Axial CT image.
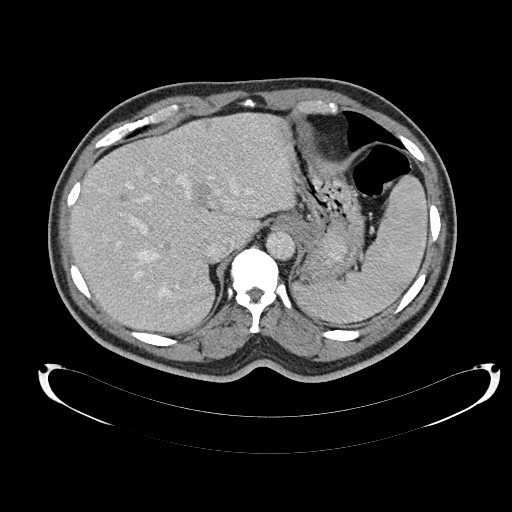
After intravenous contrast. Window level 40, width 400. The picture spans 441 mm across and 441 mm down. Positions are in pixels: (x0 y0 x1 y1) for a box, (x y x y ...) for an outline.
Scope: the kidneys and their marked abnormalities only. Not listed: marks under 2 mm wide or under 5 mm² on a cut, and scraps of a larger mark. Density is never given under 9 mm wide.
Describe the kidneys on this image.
No kidney is on this slice, which lies less than 3 cm above the level of the kidneys.